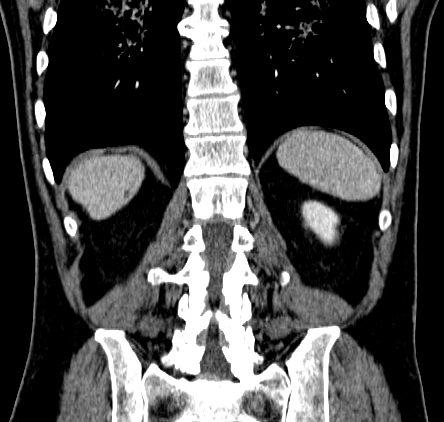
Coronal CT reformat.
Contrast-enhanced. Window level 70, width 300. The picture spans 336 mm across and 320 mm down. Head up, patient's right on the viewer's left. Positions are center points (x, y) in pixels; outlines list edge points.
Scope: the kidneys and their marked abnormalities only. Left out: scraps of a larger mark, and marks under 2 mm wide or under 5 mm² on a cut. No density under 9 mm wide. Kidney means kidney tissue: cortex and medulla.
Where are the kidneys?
The right kidney is not seen on this cut. Left kidney tissue: outline (305, 204) (322, 204) (327, 208) (329, 208) (337, 216) (337, 237) (333, 243) (329, 243) (327, 240) (323, 238) (320, 234) (317, 233) (315, 230) (313, 230) (306, 223) (304, 216).
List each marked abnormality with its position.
The left kidney shows no marked lesion here.